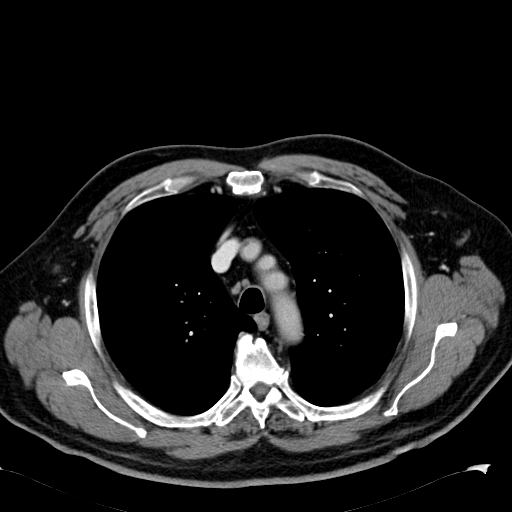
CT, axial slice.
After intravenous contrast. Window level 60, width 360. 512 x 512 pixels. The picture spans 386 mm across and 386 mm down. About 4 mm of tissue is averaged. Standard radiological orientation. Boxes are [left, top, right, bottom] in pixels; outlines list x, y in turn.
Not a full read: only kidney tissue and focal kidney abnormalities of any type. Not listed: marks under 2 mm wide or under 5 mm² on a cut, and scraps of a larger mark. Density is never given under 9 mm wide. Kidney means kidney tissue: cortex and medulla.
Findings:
The slice lies above the level of the kidney, by about 24 cm; no kidney tissue is cut.